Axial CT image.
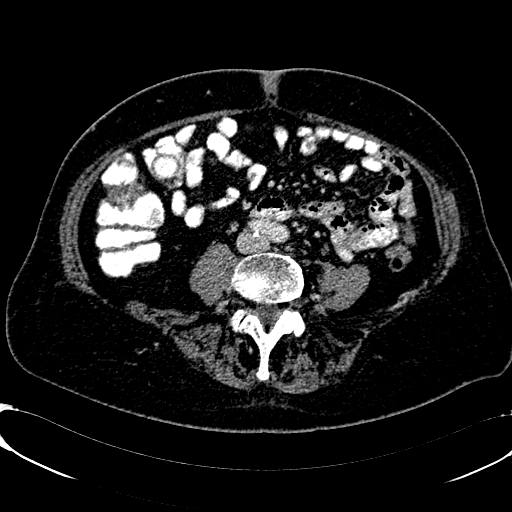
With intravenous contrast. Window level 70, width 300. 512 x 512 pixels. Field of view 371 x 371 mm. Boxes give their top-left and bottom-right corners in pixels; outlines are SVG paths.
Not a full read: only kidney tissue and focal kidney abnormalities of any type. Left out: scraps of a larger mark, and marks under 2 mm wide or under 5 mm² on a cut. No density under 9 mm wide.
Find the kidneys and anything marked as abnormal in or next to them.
This slice is less than 3 cm below the level of the kidneys and shows no kidney.